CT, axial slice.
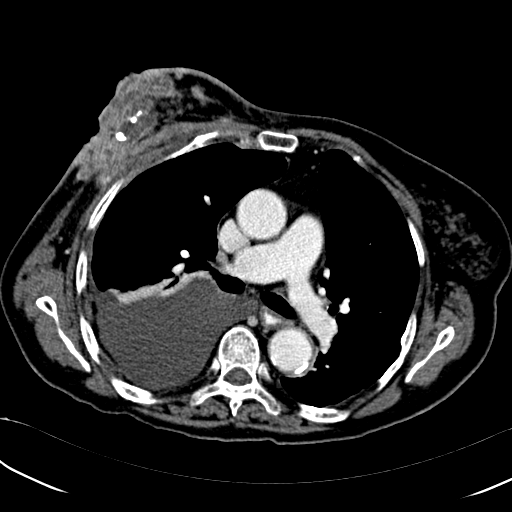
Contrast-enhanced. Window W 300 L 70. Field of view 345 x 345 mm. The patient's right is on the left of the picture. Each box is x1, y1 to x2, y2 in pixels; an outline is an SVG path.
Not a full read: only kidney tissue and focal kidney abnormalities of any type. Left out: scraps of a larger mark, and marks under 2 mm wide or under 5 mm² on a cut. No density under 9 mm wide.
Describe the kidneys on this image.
The slice lies above the level of the kidney, by roughly 14 cm; no kidney tissue is cut.